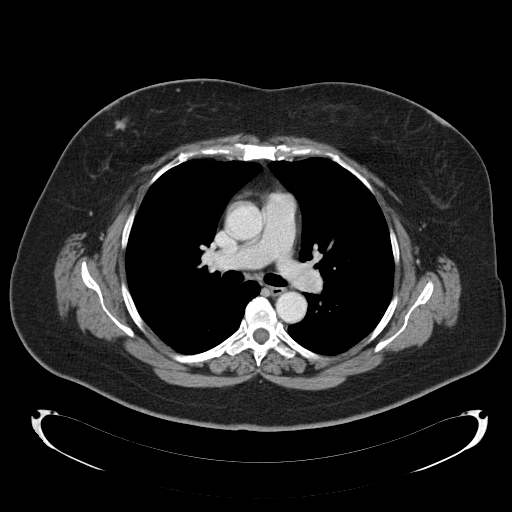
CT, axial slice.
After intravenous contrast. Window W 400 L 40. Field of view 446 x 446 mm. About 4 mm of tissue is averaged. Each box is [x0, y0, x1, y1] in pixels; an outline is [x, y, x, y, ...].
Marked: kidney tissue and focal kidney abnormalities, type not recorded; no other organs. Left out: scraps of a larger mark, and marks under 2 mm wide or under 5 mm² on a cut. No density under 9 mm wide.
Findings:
This slice is about 16 cm above the level of the kidneys and shows no kidney.